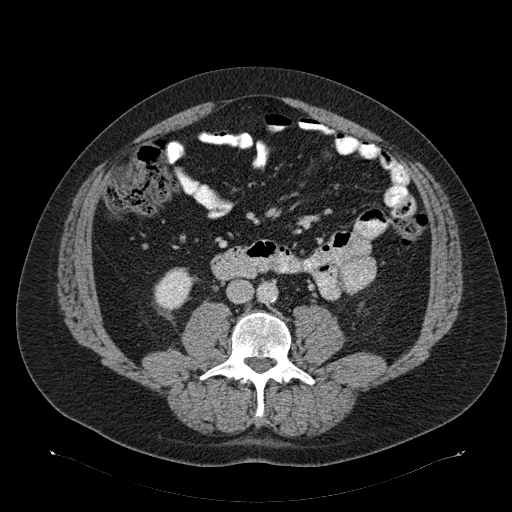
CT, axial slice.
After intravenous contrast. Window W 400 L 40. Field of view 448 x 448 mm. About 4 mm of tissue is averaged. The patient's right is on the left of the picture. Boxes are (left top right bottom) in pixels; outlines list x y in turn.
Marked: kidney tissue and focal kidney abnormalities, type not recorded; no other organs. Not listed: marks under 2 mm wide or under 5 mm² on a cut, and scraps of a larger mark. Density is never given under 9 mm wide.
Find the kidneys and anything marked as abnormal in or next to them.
Right kidney tissue: (153 267 194 312); the slice crosses its lower pole. The left kidney is not seen on this cut.